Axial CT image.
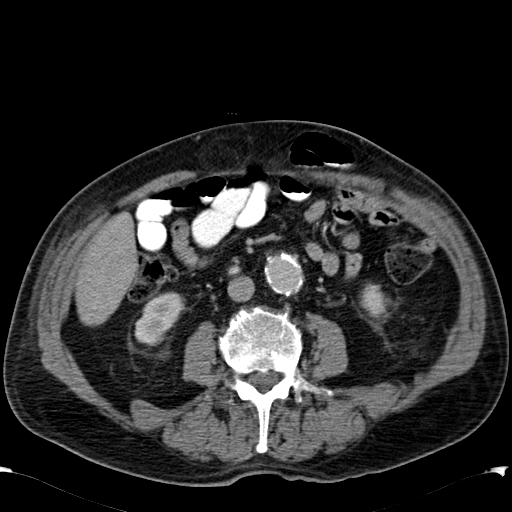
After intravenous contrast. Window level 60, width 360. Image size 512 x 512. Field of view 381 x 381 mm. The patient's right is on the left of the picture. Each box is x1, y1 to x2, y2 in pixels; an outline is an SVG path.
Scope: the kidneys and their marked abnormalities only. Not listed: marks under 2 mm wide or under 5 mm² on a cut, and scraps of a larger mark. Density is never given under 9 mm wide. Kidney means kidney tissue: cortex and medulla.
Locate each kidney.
Right kidney x1=133 y1=291 x2=184 y2=347, at the level of its lower pole. The left renal parenchyma is at x1=360 y1=284 x2=386 y2=317; the slice crosses its lower pole.
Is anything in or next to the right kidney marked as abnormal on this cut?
Yes. Right renal focal lesion, at x1=159 y1=347 x2=171 y2=359; seen only at its margin on this cut.
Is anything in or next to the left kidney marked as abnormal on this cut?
No. The left kidney shows no marked focal lesion here.